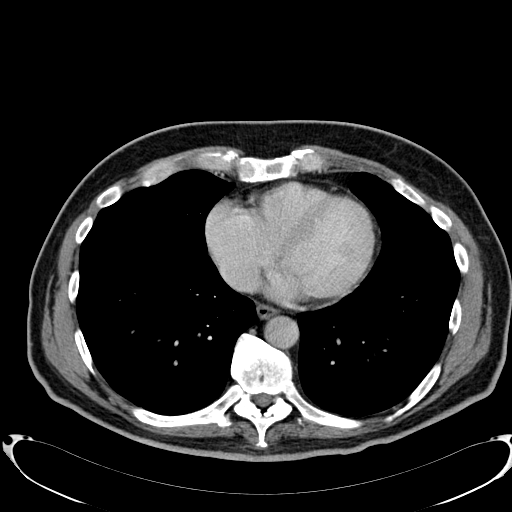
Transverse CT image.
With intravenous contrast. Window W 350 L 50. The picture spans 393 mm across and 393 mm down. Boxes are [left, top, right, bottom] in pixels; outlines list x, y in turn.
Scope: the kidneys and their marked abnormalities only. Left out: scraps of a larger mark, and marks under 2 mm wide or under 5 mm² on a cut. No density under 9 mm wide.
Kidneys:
No kidney is on this slice, which lies roughly 10 cm above the level of the kidneys.